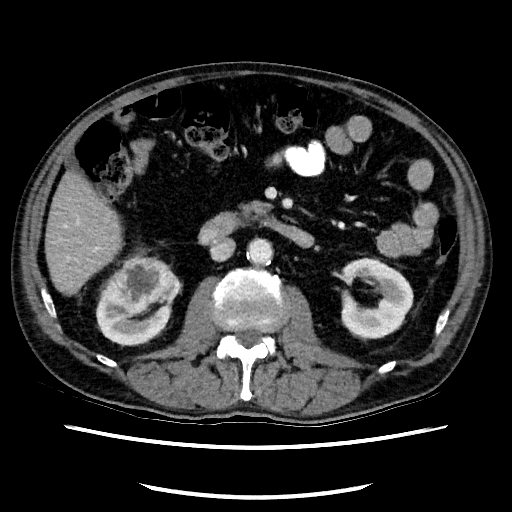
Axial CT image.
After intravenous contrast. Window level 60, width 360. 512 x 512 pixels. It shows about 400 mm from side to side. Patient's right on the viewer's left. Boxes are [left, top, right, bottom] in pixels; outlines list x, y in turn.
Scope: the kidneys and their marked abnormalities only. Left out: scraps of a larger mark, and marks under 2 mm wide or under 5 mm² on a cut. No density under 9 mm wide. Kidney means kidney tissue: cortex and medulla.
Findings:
Right kidney tissue: outline [132, 257, 153, 258, 153, 260, 162, 262, 178, 278, 180, 286, 177, 295, 170, 303, 168, 304, 159, 300, 155, 301, 147, 309, 140, 311, 131, 317, 131, 318, 135, 321, 140, 320, 156, 313, 161, 307, 167, 305, 170, 307, 171, 317, 165, 328, 148, 342, 139, 345, 120, 345, 116, 341, 105, 336, 97, 320, 96, 312, 101, 298, 102, 290, 118, 271, 122, 263]. Left kidney tissue: outline [362, 259, 378, 260, 381, 262, 383, 262, 384, 264, 389, 266, 390, 268, 397, 270, 399, 273, 401, 273, 404, 276, 404, 278, 406, 279, 408, 283, 410, 284, 410, 286, 412, 289, 412, 293, 413, 294, 412, 306, 410, 310, 408, 311, 406, 316, 404, 317, 404, 320, 402, 325, 400, 326, 397, 330, 395, 330, 393, 333, 385, 335, 384, 337, 381, 338, 361, 338, 358, 337, 357, 335, 353, 334, 351, 331, 343, 324, 342, 321, 343, 293, 344, 292, 347, 292, 349, 294, 349, 296, 351, 297, 359, 306, 363, 308, 375, 308, 377, 307, 379, 301, 381, 298, 383, 297, 383, 295, 381, 294, 380, 292, 379, 285, 375, 280, 372, 280, 370, 278, 368, 279, 366, 278, 354, 278, 353, 279, 350, 279, 349, 279, 350, 280, 351, 280, 346, 280, 343, 278, 343, 269, 345, 268, 348, 264, 350, 264, 351, 262, 353, 261, 361, 260].
| Finding and side | Description | Size on this cut | Attenuation | Position |
|---|---|---|---|---|
| lesion, right kidney | anterior part | 33 by 26 mm | about 25 HU inside, darker than the nearby kidney tissue (about 130 HU) | [121, 263, 160, 304] |
The left kidney shows no marked lesion here.